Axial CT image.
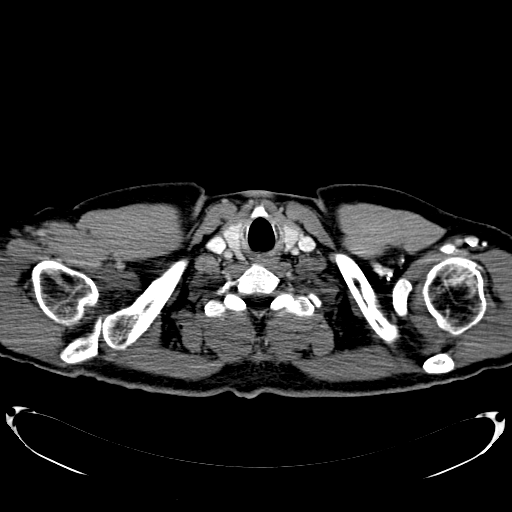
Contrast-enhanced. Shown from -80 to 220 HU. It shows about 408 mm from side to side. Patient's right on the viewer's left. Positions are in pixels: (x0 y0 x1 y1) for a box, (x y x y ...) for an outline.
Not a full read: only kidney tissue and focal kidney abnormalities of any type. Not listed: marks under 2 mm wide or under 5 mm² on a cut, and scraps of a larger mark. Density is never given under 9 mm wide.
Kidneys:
This slice is roughly 32 cm above the level of the kidneys and shows no kidney.